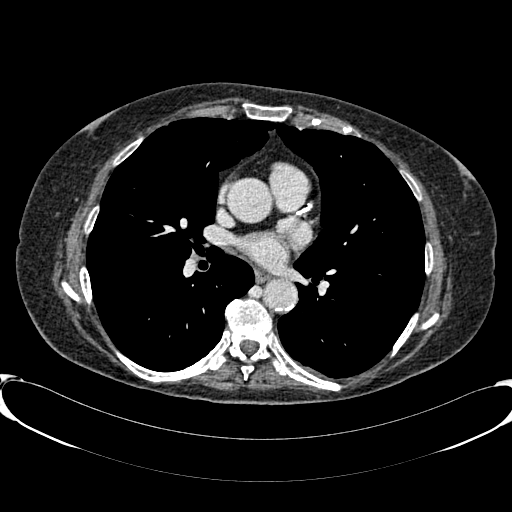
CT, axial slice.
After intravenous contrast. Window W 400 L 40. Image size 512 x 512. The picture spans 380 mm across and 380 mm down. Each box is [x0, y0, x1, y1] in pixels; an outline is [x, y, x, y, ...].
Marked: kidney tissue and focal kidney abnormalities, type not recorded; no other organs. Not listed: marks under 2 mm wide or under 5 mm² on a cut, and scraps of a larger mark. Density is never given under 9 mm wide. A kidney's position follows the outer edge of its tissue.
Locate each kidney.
The slice lies above the level of the kidney, by about 16 cm; no kidney tissue is cut.
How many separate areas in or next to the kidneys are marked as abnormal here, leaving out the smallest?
None.